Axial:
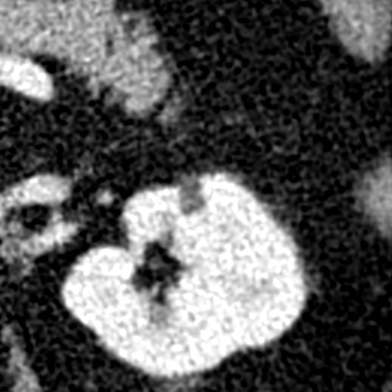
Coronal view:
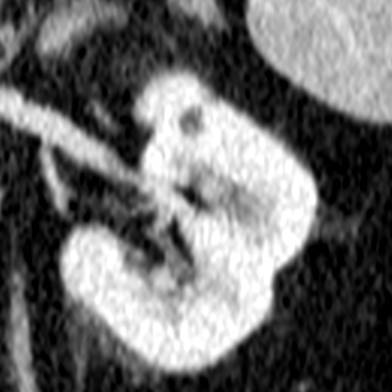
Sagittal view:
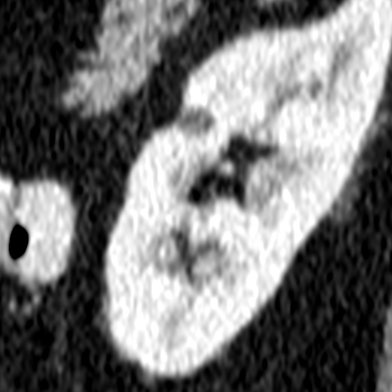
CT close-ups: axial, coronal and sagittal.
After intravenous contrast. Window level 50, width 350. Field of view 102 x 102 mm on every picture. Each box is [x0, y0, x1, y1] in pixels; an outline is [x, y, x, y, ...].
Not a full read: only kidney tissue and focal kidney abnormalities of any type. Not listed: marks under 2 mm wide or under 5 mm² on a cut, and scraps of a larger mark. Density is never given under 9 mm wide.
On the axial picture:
Left kidney tissue: outline [205, 173, 230, 176, 234, 182, 248, 188, 250, 193, 264, 204, 265, 210, 273, 216, 274, 220, 285, 228, 286, 235, 292, 245, 292, 253, 298, 257, 298, 265, 304, 281, 304, 303, 298, 313, 297, 320, 293, 321, 285, 332, 272, 342, 267, 342, 263, 348, 236, 351, 227, 360, 209, 369, 203, 369, 200, 375, 191, 375, 188, 378, 166, 378, 163, 375, 151, 375, 147, 369, 121, 360, 108, 347, 107, 343, 100, 339, 66, 305, 65, 282, 72, 267, 76, 266, 87, 252, 94, 251, 99, 245, 119, 245, 135, 265, 135, 283, 138, 289, 146, 291, 157, 305, 163, 305, 168, 295, 176, 290, 183, 266, 174, 253, 174, 248, 167, 243, 158, 239, 152, 242, 138, 242, 132, 236, 132, 230, 123, 221, 123, 213, 126, 204, 139, 194, 145, 194, 148, 188, 154, 185, 176, 185, 180, 189, 180, 207, 185, 215, 190, 215, 204, 207, 202, 196, 204, 187, 197, 177]; the slice crosses its mid portion.
The left kidney has a focal abnormality of 11 x 8 mm, anterior part, at [175, 171, 206, 217].
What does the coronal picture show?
Left kidney [59, 76, 323, 376].
- The left kidney has a focal abnormality of 8 x 7 mm, at [178, 104, 206, 136].
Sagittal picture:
Left kidney tissue: outline [348, 0, 391, 0, 391, 48, 387, 80, 381, 91, 381, 103, 376, 123, 366, 138, 362, 152, 354, 162, 347, 183, 333, 207, 300, 244, 280, 283, 273, 288, 264, 305, 255, 311, 254, 316, 244, 324, 219, 354, 183, 378, 148, 377, 141, 367, 120, 352, 107, 315, 107, 247, 112, 242, 113, 229, 127, 201, 131, 171, 141, 156, 144, 146, 151, 135, 158, 133, 172, 123, 186, 134, 206, 134, 210, 130, 213, 123, 212, 116, 198, 107, 186, 109, 185, 96, 188, 85, 197, 72, 222, 49, 244, 36, 264, 34, 277, 29, 298, 30, 308, 25, 320, 24, 330, 18].
- 10 x 7 mm focal abnormality of the left kidney, anterior part, at [172, 105, 216, 137].
Axial [175, 171, 206, 217], coronal [178, 104, 206, 136] and sagittal [172, 105, 216, 137] show the same focal abnormality: left kidney, anterior mid portion, 7 mm wide, 11 mm deep and 7 mm tall on these cuts.